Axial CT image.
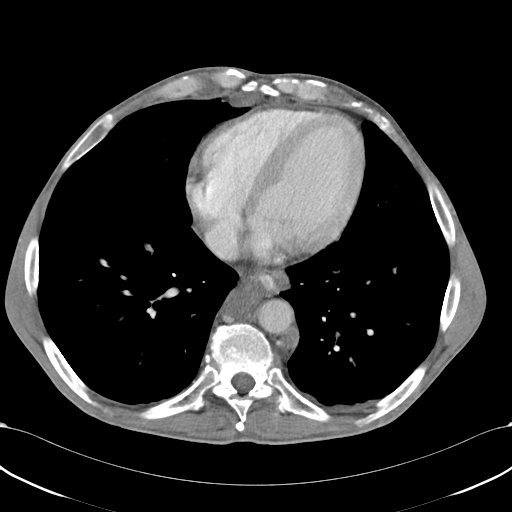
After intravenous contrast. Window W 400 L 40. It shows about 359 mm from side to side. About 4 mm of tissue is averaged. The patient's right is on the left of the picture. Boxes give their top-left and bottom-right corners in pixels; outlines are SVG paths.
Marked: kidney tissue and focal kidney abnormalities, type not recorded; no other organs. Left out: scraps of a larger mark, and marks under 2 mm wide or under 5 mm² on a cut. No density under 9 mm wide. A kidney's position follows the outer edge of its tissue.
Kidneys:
This slice is about 12 cm above the level of the kidney and shows no kidney.